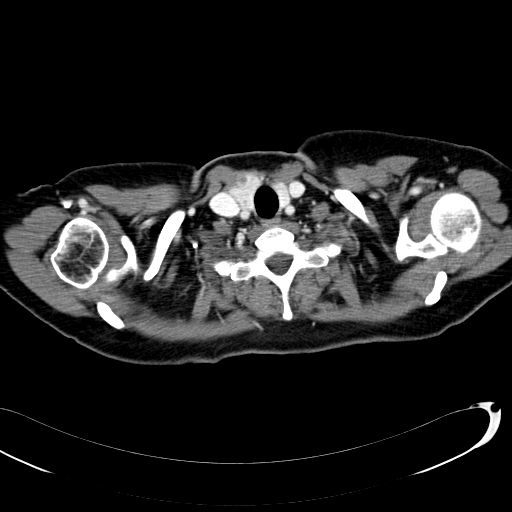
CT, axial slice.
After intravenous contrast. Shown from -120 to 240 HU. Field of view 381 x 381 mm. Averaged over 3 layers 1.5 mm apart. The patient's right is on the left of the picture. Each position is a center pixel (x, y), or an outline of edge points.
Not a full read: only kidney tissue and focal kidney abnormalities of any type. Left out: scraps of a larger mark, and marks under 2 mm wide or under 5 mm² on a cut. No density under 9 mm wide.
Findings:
No kidney is on this slice, which lies roughly 27 cm above the level of the kidneys.